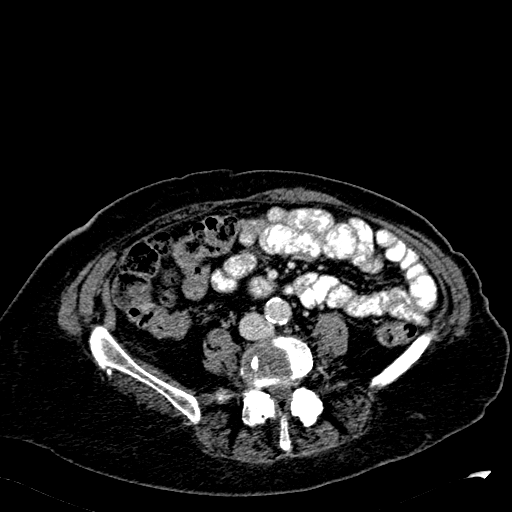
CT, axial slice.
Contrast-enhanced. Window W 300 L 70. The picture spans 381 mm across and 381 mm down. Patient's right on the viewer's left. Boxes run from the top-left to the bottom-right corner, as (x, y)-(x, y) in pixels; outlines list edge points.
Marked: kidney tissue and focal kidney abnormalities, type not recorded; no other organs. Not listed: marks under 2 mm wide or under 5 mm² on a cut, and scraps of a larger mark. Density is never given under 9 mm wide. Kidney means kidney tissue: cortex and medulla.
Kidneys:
No kidney is on this slice, which lies less than 3 cm below the level of the kidneys.